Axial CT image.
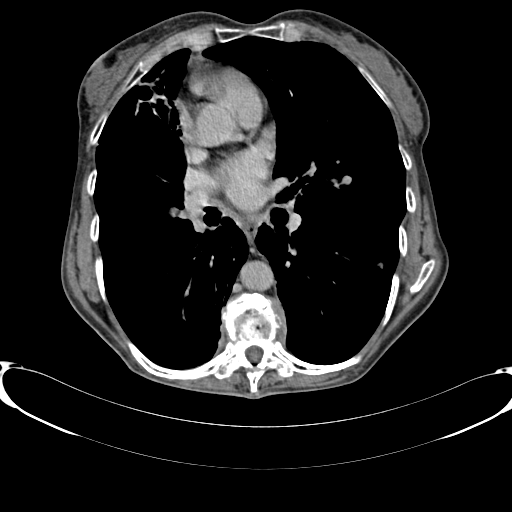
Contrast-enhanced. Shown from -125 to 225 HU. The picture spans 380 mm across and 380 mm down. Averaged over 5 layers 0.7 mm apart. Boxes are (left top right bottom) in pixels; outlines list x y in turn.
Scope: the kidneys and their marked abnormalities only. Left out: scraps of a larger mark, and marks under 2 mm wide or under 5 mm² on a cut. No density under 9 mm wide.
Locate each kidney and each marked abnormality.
The slice lies above the level of the kidneys, by about 8 cm; no kidney tissue is cut.